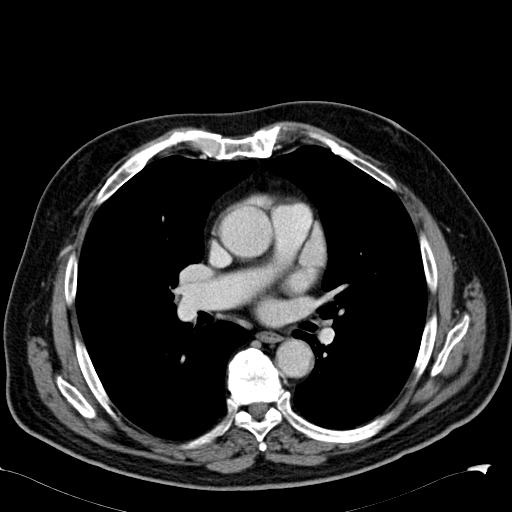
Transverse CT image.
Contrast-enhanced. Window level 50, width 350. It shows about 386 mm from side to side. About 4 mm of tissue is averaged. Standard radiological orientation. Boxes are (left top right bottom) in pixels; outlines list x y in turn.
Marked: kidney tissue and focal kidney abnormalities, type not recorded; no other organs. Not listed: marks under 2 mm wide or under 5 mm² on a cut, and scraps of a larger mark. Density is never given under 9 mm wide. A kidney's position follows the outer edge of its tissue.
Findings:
This slice is about 17 cm above the level of the kidney and shows no kidney.